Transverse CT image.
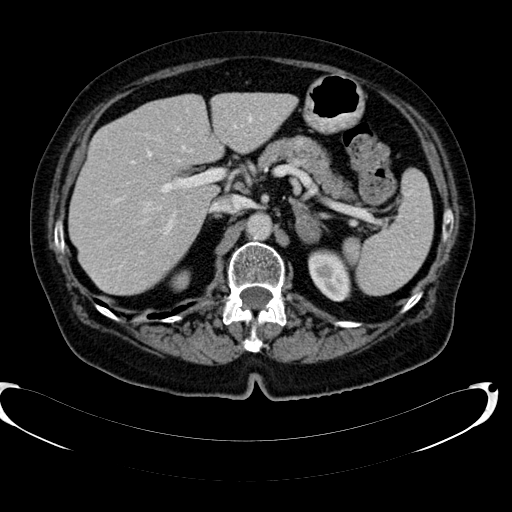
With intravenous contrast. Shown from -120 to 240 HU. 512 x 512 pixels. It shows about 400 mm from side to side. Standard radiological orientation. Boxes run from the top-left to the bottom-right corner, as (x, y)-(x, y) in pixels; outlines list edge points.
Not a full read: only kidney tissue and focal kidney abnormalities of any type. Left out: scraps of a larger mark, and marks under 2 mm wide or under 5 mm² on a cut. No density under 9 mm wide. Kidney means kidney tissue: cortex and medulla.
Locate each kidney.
Right kidney (170, 271)-(191, 291), cut through its upper third. The left renal parenchyma is at (306, 250)-(351, 303), at the level of its upper third.
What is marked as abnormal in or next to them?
None to list on this cut.